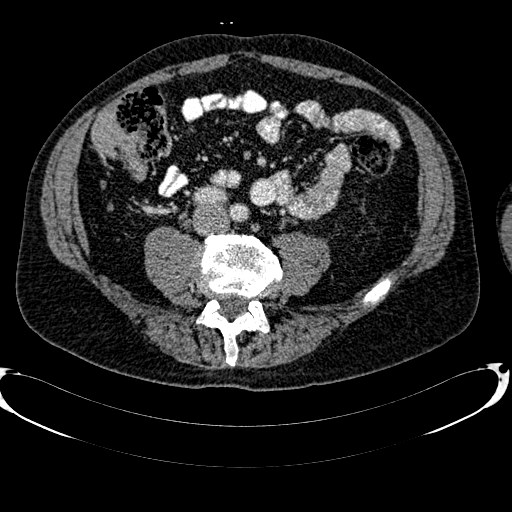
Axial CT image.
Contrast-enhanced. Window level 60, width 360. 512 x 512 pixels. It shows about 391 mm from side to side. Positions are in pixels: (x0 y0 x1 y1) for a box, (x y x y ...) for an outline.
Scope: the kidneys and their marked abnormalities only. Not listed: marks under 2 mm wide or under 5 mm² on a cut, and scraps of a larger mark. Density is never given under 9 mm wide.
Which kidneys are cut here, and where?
This slice is less than 3 cm below the level of the kidneys and shows no kidney.
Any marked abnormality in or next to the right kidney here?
No.
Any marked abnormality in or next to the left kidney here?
No.